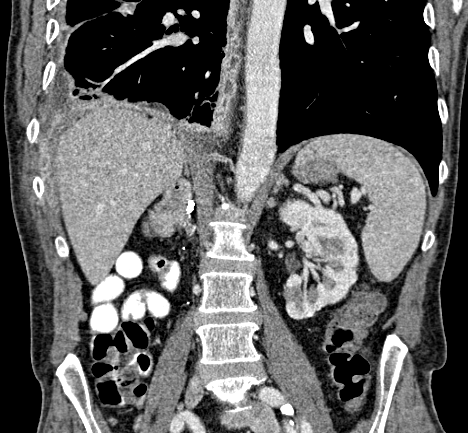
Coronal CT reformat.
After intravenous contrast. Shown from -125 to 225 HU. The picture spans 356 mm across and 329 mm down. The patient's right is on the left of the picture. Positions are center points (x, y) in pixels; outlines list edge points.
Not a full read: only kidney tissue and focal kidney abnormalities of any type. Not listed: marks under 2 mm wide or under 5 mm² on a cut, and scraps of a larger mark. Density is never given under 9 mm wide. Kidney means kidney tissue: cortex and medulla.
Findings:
No right kidney on this image. Left kidney tissue: outline (292, 200) (305, 201) (313, 206) (318, 205) (328, 207) (335, 212) (341, 214) (358, 245) (359, 256) (358, 278) (347, 293) (346, 297) (337, 304) (325, 306) (312, 317) (301, 320) (292, 318) (286, 310) (287, 301) (294, 302) (298, 306) (299, 306) (303, 299) (303, 293) (300, 290) (299, 285) (285, 287) (288, 278) (292, 275) (300, 275) (303, 278) (303, 284) (306, 288) (315, 287) (317, 285) (317, 281) (320, 281) (324, 277) (324, 269) (326, 264) (318, 256) (314, 256) (312, 244) (308, 240) (303, 231) (298, 228) (289, 228) (280, 221) (280, 209) (284, 204).
[{"finding": "abnormality", "kidney": "left", "site": "medial lower third", "size": "18 mm", "density": "attenuation near 65 HU, darker than the nearby kidney tissue (about 135 HU)", "location": "center (293, 295)"},
{"finding": "abnormality", "kidney": "left", "notes": "under 5 mm on this cut", "location": "center (351, 254)"}]